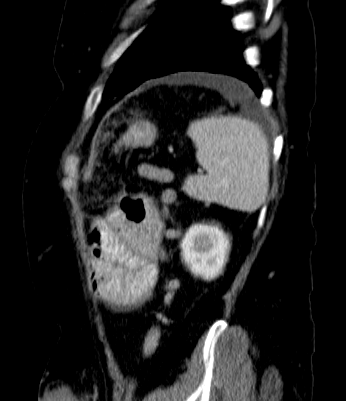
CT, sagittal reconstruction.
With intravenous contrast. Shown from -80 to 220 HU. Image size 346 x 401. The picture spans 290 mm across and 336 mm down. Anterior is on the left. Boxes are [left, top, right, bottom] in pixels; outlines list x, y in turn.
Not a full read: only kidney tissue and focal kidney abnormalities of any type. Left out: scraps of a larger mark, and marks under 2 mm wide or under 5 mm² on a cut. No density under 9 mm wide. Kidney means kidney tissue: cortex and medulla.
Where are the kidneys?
The left renal parenchyma is at [178, 222, 232, 282].
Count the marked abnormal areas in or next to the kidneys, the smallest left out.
None to list on this cut.